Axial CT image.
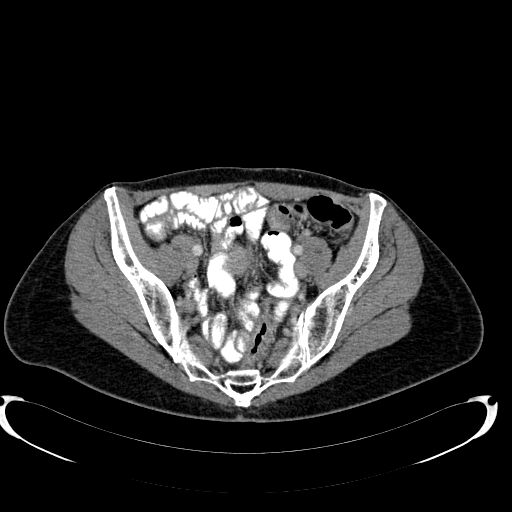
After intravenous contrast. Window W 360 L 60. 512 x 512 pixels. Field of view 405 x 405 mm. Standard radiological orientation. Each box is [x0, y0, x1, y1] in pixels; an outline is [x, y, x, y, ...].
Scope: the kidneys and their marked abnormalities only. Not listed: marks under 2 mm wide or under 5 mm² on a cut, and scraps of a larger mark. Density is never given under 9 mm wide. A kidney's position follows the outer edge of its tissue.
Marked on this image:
This slice is about 11 cm below the level of the kidney and shows no kidney.